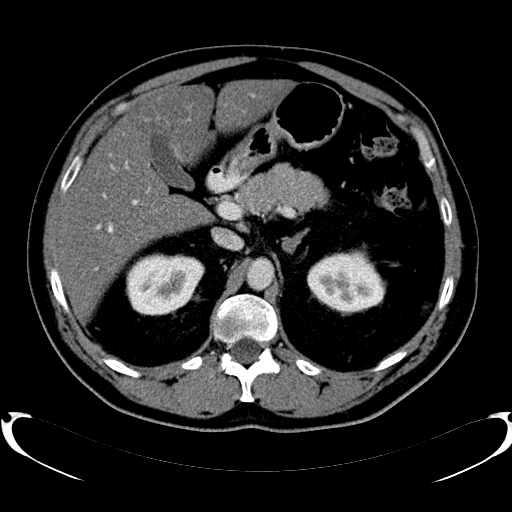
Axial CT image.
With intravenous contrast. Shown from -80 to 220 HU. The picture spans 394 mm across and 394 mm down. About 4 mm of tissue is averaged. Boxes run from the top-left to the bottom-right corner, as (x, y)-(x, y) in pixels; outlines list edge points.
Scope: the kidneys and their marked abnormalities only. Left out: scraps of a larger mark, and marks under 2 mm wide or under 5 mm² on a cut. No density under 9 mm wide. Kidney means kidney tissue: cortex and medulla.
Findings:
Right kidney (124, 253)-(206, 317), cut through its upper third. Left kidney tissue: (306, 250)-(386, 315), at the level of its upper third.
No focal abnormality is marked in either kidney on this image.